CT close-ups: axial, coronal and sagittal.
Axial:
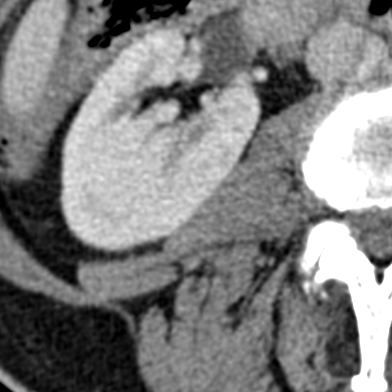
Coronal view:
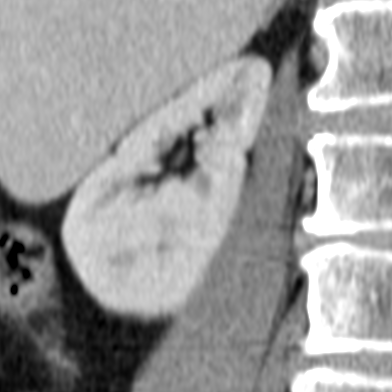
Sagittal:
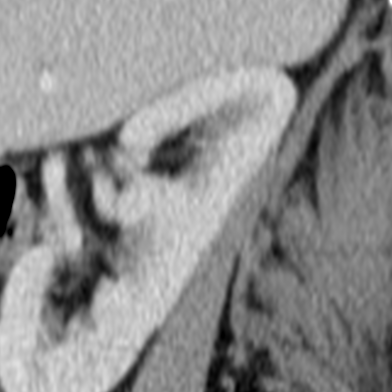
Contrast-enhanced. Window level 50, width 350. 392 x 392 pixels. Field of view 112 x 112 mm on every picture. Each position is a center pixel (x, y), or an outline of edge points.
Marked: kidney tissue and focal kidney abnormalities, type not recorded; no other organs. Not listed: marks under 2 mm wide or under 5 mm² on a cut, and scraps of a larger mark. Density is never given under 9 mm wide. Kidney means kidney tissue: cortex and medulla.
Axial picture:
Right kidney tissue: outline (160, 27) (168, 27) (171, 32) (178, 32) (184, 37) (184, 49) (179, 53) (179, 72) (176, 80) (168, 83) (156, 83) (153, 88) (149, 88) (140, 97) (137, 102) (139, 115) (144, 115) (154, 122) (170, 122) (175, 125) (180, 125) (186, 120) (192, 119) (201, 110) (204, 98) (213, 98) (218, 91) (233, 88) (236, 83) (244, 83) (259, 98) (259, 119) (252, 126) (249, 139) (245, 141) (240, 155) (235, 158) (232, 170) (218, 182) (215, 192) (198, 205) (182, 225) (173, 227) (168, 234) (156, 237) (152, 242) (130, 244) (127, 249) (104, 249) (101, 244) (89, 244) (81, 241) (81, 238) (74, 234) (71, 226) (66, 221) (66, 214) (62, 207) (62, 174) (64, 172) (64, 147) (67, 132) (71, 130) (74, 120) (79, 117) (81, 106) (86, 103) (91, 89) (96, 86) (98, 77) (103, 74) (106, 66) (113, 62) (115, 53) (131, 39) (136, 39) (139, 34) (157, 32), cut through its interpolar region.
The right kidney shows no marked focal lesion here.
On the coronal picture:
Right kidney tissue: outline (244, 60) (258, 60) (266, 63) (271, 69) (271, 87) (256, 136) (245, 154) (241, 186) (230, 223) (211, 259) (206, 274) (176, 307) (167, 309) (152, 317) (138, 317) (131, 313) (121, 313) (105, 307) (92, 296) (62, 244) (62, 228) (67, 210) (79, 189) (79, 185) (97, 164) (107, 158) (120, 142) (137, 127) (141, 120) (217, 69).
The right kidney shows no marked focal lesion here.
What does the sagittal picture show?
Right kidney tissue: outline (250, 65) (277, 68) (291, 83) (296, 90) (296, 100) (292, 112) (280, 139) (259, 172) (247, 186) (218, 234) (206, 246) (192, 274) (179, 290) (155, 328) (148, 335) (141, 349) (134, 355) (128, 369) (120, 375) (119, 381) (108, 391) (5, 391) (0, 383) (0, 313) (2, 296) (26, 248) (48, 245) (62, 252) (47, 294) (46, 316) (52, 322) (57, 336) (63, 338) (71, 332) (76, 322) (87, 316) (88, 311) (95, 302) (99, 289) (115, 275) (125, 253) (125, 237) (122, 228) (108, 220) (100, 212) (101, 200) (115, 197) (124, 190) (131, 179) (131, 174) (128, 170) (129, 153) (123, 141) (125, 122) (138, 110) (194, 80) (224, 70).
No focal abnormality is marked in the right kidney on this image.